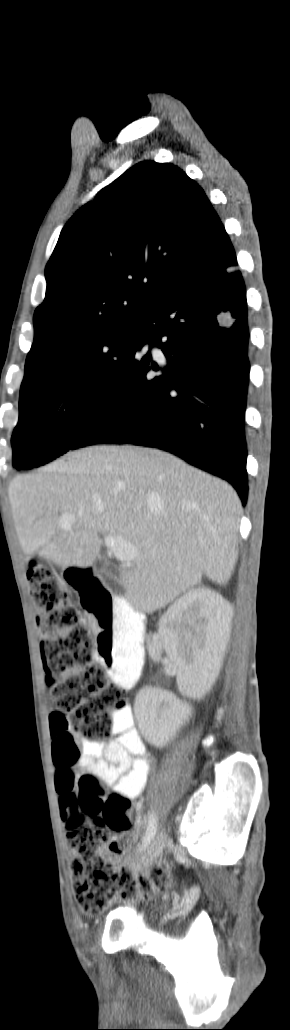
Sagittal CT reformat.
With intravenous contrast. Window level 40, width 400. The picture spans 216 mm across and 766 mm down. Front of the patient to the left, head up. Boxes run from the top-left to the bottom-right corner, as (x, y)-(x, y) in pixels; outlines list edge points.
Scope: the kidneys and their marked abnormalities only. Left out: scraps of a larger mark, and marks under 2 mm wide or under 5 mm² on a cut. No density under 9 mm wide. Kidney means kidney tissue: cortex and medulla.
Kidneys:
Right kidney tissue: in two parts, outline (145, 687) (155, 687) (171, 691) (180, 701) (185, 700) (193, 713) (183, 723) (182, 727) (178, 730) (177, 733) (163, 747) (157, 747) (146, 740) (141, 733) (135, 717) (134, 706) (136, 697) (139, 692) and outline (199, 587) (207, 587) (217, 594) (222, 595) (222, 597) (228, 601) (232, 606) (233, 615) (230, 620) (231, 634) (227, 642) (225, 657) (218, 677) (215, 680) (214, 685) (210, 687) (210, 691) (204, 694) (199, 699) (191, 700) (188, 698) (184, 698) (184, 696) (177, 687) (178, 677) (176, 670) (167, 655) (161, 640) (158, 638) (158, 632) (160, 627) (160, 620) (170, 606) (190, 589) (195, 589).
The right kidney shows no marked lesion here.